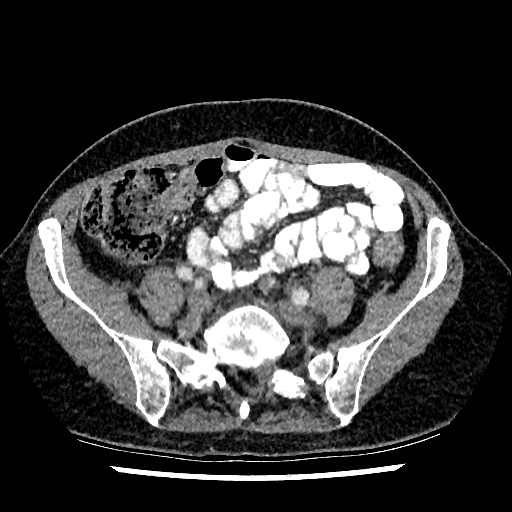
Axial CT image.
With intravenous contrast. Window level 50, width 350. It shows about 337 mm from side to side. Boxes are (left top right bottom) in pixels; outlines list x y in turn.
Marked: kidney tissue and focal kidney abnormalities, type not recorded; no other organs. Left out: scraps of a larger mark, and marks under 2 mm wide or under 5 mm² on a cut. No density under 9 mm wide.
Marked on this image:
This slice is about 6 cm below the level of the kidneys and shows no kidney.